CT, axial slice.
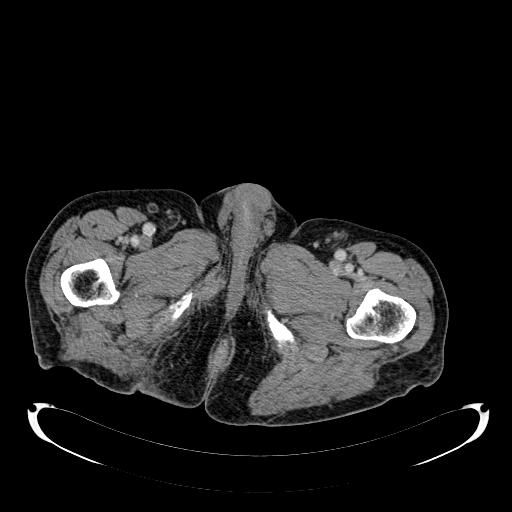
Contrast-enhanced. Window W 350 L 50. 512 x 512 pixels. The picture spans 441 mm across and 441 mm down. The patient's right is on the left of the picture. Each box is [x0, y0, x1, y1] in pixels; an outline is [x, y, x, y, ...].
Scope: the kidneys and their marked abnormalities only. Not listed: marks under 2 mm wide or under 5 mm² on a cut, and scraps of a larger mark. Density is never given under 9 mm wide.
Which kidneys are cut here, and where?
No kidney is on this slice, which lies about 20 cm below the level of the kidneys.
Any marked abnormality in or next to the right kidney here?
No.
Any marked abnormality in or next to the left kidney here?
No.